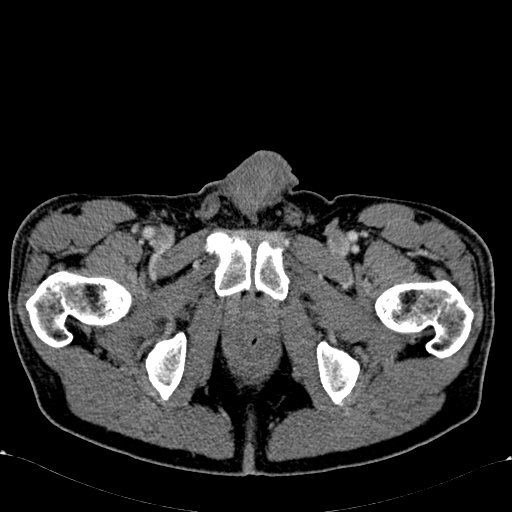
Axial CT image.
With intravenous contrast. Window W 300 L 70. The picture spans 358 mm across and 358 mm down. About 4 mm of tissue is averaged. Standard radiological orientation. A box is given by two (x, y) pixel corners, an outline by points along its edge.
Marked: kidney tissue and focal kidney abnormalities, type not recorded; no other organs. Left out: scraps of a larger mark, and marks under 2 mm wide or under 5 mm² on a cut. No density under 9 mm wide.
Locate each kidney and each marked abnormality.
No kidney is on this slice, which lies about 20 cm below the level of the kidney.